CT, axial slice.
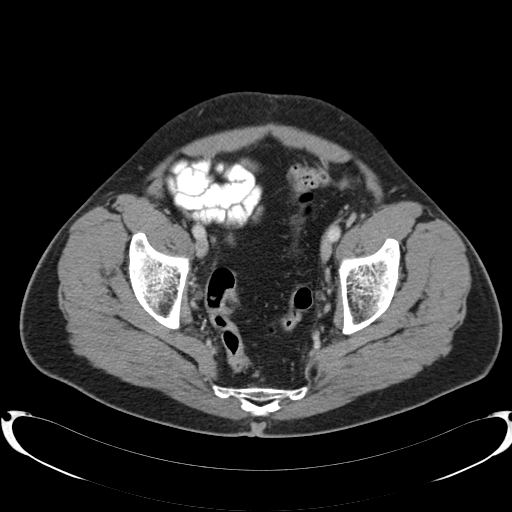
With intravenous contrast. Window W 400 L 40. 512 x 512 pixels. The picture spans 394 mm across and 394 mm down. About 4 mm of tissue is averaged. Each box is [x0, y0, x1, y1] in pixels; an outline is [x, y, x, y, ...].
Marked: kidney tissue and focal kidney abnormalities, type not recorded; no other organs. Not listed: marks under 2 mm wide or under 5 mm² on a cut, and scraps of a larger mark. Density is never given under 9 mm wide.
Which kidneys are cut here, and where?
This slice is about 14 cm below the level of the kidneys and shows no kidney.
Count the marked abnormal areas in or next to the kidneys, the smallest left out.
None.